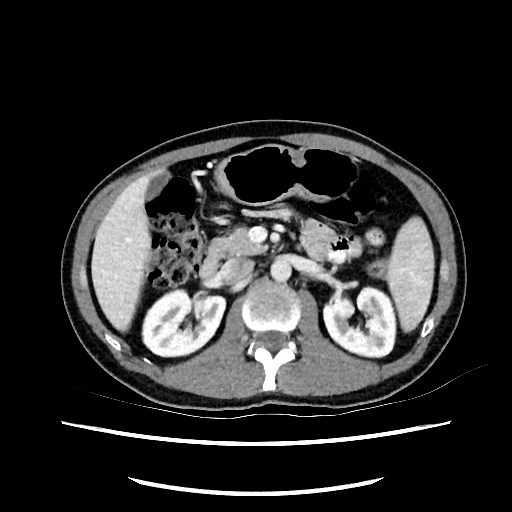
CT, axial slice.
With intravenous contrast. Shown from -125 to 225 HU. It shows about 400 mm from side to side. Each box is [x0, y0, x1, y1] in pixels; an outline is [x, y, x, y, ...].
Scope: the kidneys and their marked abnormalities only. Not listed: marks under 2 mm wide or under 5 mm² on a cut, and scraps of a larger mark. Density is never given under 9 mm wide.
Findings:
Right kidney tissue: [142, 288, 228, 359]. Left kidney [321, 286, 398, 360].
No focal abnormality is marked in either kidney on this image.